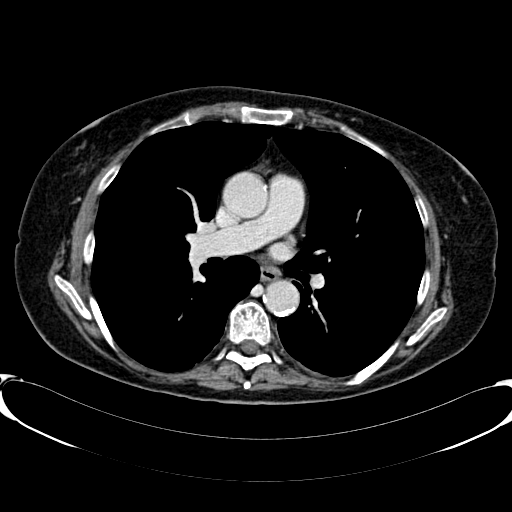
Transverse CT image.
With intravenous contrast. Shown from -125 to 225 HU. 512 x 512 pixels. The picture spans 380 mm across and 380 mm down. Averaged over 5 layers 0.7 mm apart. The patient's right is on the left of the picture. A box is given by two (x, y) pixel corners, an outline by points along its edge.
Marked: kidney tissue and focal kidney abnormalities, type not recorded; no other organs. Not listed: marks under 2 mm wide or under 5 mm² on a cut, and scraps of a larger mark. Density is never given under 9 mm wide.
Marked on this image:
The slice lies above the level of the kidney, by about 17 cm; no kidney tissue is cut.